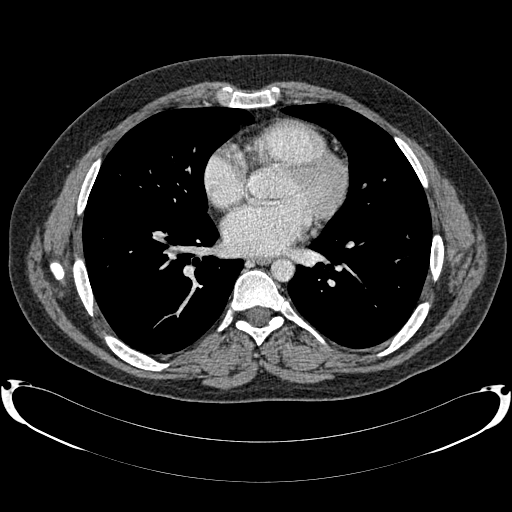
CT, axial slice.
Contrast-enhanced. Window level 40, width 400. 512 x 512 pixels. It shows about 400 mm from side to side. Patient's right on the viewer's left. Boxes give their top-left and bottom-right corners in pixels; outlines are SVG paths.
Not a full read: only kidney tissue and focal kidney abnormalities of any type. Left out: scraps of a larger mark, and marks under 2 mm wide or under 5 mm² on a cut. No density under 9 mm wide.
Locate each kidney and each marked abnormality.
This slice is about 13 cm above the level of the kidneys and shows no kidney.